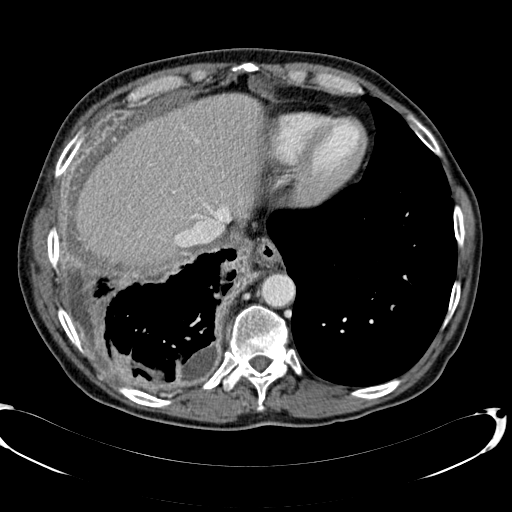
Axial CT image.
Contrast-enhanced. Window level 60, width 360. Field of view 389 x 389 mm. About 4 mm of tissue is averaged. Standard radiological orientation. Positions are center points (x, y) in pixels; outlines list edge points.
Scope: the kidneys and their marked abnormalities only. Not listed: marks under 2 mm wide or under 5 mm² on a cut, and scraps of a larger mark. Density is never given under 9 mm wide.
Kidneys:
This slice is about 5 cm above the level of the kidney and shows no kidney.